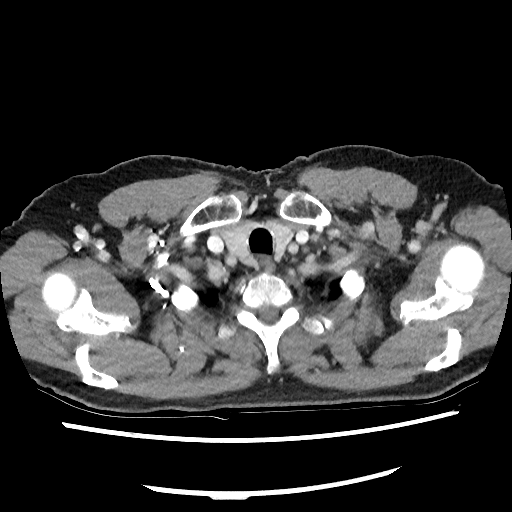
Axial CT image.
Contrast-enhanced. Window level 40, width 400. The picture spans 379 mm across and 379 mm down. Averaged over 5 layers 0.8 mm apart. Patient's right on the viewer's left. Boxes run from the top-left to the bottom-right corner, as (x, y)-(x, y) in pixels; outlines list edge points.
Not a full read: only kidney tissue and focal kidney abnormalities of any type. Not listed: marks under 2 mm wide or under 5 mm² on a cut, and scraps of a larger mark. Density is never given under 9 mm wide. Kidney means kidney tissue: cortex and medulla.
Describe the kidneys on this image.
No kidney is on this slice, which lies about 28 cm above the level of the kidneys.